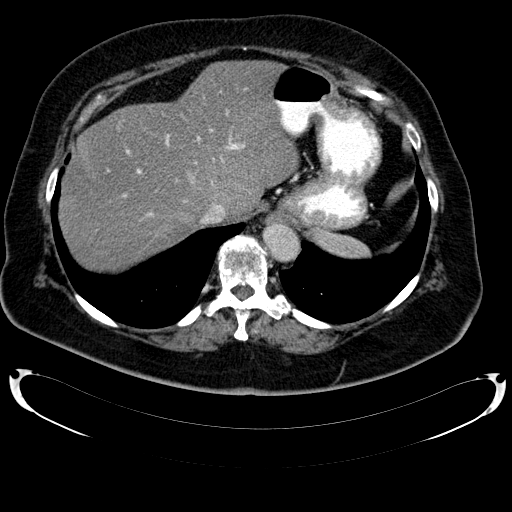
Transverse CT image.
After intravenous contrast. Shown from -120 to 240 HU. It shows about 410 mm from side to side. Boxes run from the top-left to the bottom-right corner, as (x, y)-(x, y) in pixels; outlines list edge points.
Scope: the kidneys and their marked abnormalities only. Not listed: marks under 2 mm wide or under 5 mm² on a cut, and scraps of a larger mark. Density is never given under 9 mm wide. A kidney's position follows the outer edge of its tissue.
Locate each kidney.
The slice lies above the level of the kidney, by about 7 cm; no kidney tissue is cut.
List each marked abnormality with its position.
None.